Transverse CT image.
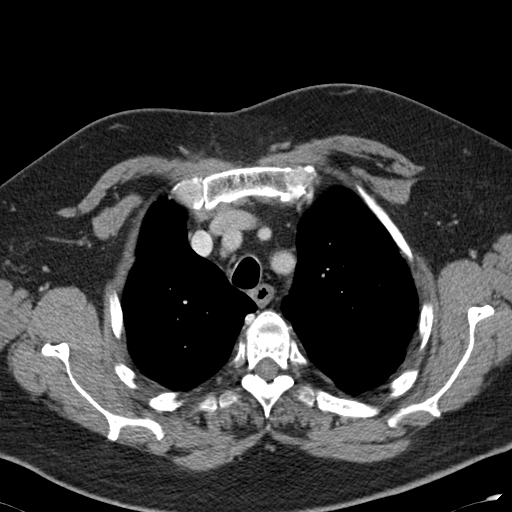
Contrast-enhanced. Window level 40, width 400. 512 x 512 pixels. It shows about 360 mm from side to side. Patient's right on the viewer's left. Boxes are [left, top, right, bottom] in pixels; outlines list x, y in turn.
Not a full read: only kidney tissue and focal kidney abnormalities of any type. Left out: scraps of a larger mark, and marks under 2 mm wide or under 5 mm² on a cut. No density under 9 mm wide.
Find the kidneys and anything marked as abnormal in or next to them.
No kidney is on this slice, which lies about 22 cm above the level of the kidneys.